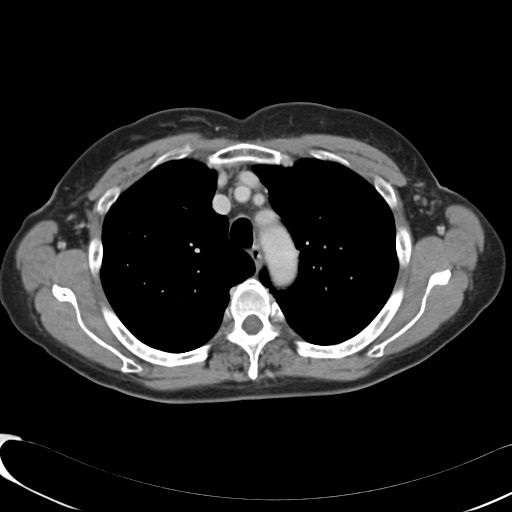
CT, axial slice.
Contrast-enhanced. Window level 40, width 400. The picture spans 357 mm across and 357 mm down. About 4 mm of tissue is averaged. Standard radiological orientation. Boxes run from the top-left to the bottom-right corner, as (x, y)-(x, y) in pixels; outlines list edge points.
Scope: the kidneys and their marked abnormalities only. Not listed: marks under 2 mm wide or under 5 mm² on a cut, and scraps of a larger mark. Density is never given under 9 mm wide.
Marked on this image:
This slice is roughly 20 cm above the level of the kidneys and shows no kidney.